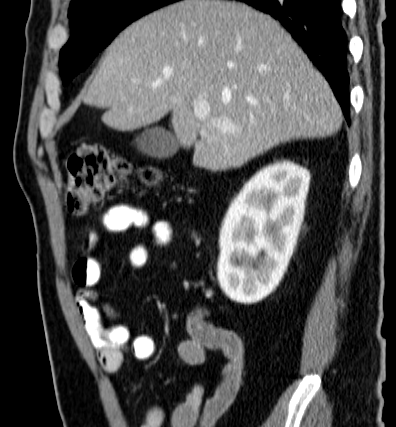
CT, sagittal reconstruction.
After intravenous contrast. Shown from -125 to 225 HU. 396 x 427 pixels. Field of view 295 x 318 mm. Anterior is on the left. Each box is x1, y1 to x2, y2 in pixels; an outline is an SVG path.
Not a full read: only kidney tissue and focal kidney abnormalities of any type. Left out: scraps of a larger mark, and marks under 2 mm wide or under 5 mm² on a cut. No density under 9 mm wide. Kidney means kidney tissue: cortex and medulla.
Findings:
The right renal parenchyma is at x1=216 y1=159 x2=313 y2=306.
No focal lesion is recorded in the right kidney on this cut.